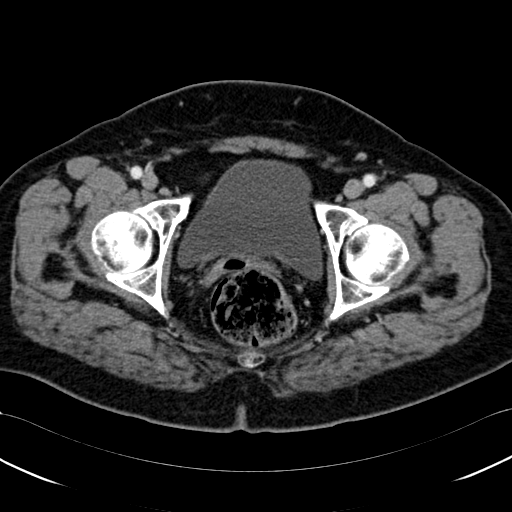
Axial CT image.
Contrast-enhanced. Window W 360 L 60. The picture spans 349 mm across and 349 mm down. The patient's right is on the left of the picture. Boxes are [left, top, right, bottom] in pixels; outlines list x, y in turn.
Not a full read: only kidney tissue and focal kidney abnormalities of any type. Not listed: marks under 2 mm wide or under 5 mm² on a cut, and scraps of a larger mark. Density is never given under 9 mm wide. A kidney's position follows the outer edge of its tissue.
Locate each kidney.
The slice lies below the level of the kidneys, by roughly 15 cm; no kidney tissue is cut.
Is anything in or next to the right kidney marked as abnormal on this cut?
No.
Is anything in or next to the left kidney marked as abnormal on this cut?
No.